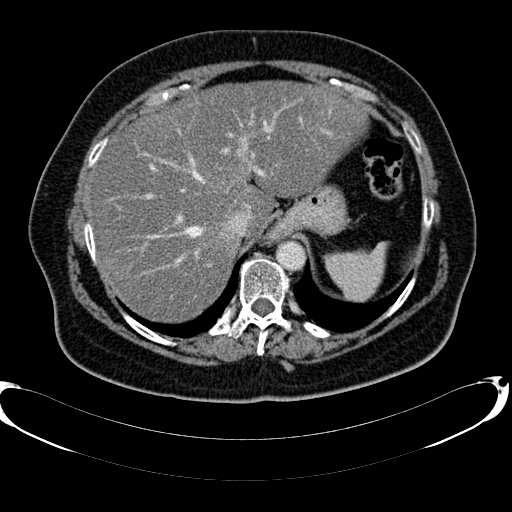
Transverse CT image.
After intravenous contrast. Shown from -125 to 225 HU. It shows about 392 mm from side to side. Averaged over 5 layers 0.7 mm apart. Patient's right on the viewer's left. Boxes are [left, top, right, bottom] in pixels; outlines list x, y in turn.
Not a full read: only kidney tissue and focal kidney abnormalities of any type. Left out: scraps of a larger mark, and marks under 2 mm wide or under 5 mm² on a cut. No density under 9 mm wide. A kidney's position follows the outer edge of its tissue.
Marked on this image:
No kidney is on this slice, which lies about 3 cm above the level of the kidneys.